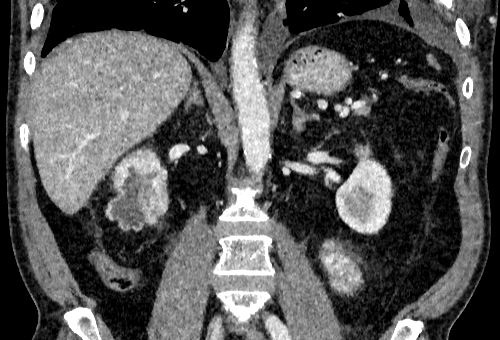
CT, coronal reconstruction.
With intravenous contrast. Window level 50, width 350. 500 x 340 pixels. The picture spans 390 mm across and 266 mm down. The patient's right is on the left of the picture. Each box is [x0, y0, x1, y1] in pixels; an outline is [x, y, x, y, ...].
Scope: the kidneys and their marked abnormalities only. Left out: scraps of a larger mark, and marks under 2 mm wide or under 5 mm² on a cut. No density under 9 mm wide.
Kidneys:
Right kidney tissue: outline [138, 150, 155, 151, 160, 161, 161, 167, 166, 170, 166, 200, 169, 203, 169, 206, 158, 223, 149, 223, 141, 225, 146, 217, 142, 211, 143, 205, 141, 203, 141, 199, 145, 199, 147, 197, 147, 192, 152, 189, 148, 184, 144, 183, 144, 180, 153, 177, 155, 175, 141, 175, 136, 172, 132, 167, 129, 170, 131, 171, 130, 175, 125, 180, 124, 186, 122, 188, 124, 195, 112, 204, 112, 218, 109, 218, 107, 215, 108, 203, 115, 196, 114, 171, 116, 166, 129, 155, 135, 153]. Left kidney tissue: [334, 143, 395, 237].
49 by 31 mm lesion of the right kidney, lateral part, outline [131, 167, 142, 175, 146, 174, 147, 176, 149, 174, 155, 174, 154, 177, 144, 181, 144, 182, 149, 184, 149, 186, 152, 190, 147, 193, 146, 199, 141, 200, 141, 202, 143, 204, 142, 210, 146, 216, 145, 220, 140, 224, 142, 226, 141, 229, 123, 229, 123, 222, 120, 220, 113, 219, 111, 214, 112, 203, 124, 194, 122, 187, 124, 185, 124, 180, 130, 174, 131, 172, 129, 169]; average density 25 HU, hypodense to the adjacent parenchyma (130 HU). Right renal lesion, at [160, 164, 167, 170]; smaller than 5 mm in this plane.
No lesion is recorded in the left kidney on this cut.
Summary: two marked lesions.